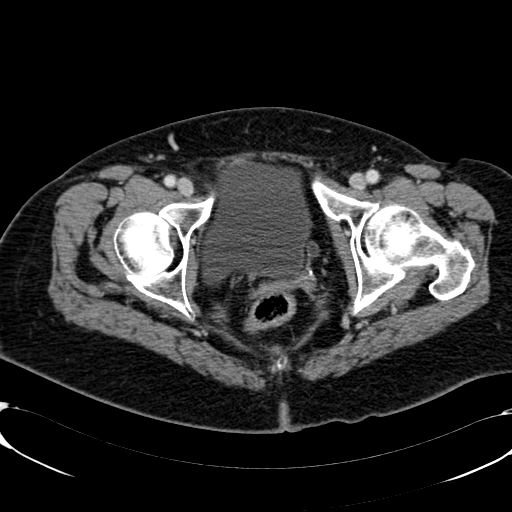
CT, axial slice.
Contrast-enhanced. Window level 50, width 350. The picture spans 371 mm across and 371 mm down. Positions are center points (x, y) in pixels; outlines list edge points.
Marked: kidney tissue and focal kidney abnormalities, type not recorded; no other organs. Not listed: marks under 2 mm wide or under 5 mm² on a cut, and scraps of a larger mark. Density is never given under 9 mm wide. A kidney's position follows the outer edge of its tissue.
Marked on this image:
This slice is roughly 17 cm below the level of the kidneys and shows no kidney.